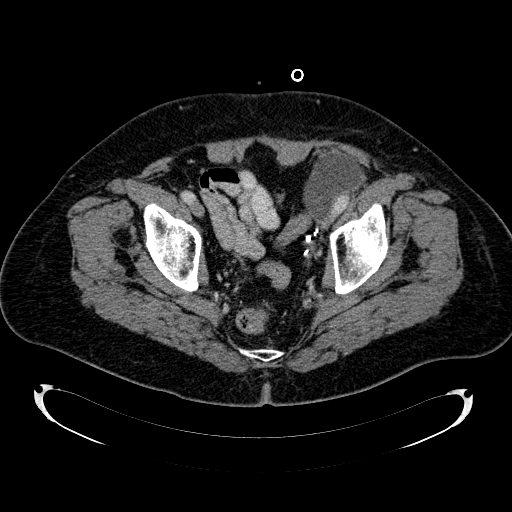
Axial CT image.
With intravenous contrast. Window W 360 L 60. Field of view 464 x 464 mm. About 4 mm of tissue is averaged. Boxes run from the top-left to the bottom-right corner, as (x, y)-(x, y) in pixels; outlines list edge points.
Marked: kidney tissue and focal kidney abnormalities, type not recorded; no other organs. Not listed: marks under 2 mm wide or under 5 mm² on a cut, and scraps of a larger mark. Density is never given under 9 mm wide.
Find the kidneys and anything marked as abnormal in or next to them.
The slice lies below the level of the kidneys, by roughly 16 cm; no kidney tissue is cut.